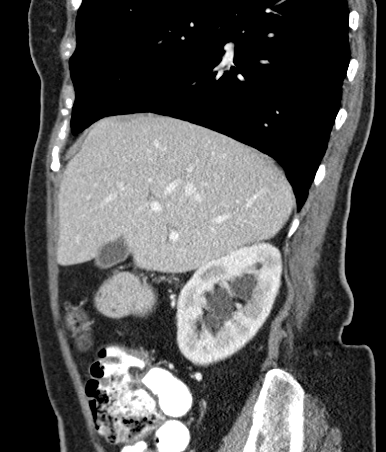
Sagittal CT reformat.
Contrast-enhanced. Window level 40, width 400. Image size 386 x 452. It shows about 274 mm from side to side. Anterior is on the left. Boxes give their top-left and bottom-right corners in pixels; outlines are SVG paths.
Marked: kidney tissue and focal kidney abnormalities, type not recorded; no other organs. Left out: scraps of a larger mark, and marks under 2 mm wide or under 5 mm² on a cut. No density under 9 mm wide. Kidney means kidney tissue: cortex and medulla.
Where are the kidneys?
Right kidney tissue: x1=175 y1=241 x2=284 y2=367.
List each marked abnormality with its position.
- Focal lesion of the right kidney, at x1=242 y1=270 x2=248 y2=275; seen only at its margin on this cut.